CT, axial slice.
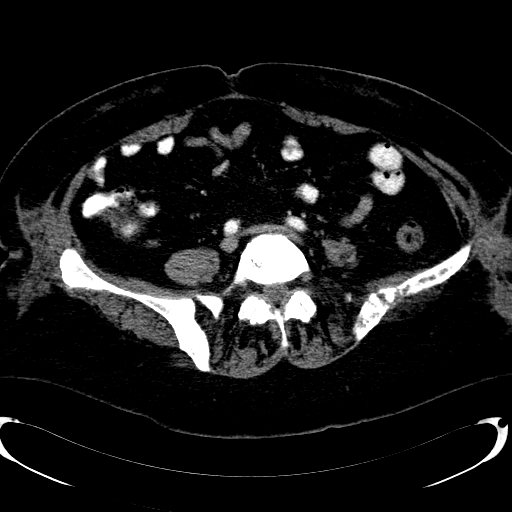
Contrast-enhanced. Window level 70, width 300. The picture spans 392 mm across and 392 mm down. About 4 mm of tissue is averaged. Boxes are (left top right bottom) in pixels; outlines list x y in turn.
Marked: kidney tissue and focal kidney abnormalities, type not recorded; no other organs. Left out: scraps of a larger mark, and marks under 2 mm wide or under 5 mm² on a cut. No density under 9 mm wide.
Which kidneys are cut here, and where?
The slice lies below the level of the kidneys, by roughly 6 cm; no kidney tissue is cut.
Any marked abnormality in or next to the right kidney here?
No.
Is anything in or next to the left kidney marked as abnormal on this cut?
No.